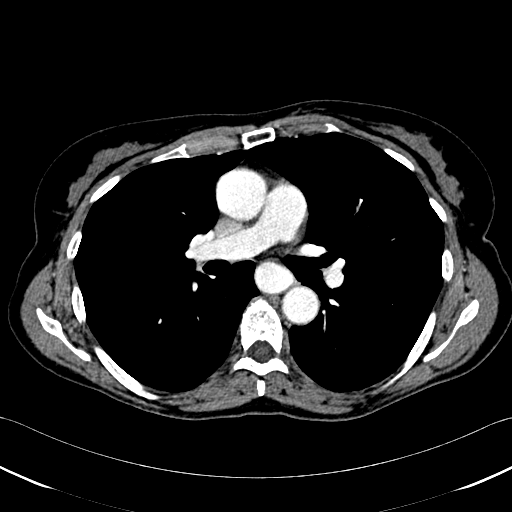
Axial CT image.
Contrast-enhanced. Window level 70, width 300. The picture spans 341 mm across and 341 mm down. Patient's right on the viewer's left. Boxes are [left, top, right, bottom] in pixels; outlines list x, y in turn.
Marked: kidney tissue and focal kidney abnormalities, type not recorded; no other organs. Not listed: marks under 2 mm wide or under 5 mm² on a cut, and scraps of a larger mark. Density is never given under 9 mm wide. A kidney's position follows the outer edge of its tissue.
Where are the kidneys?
The slice lies above the level of the kidneys, by roughly 12 cm; no kidney tissue is cut.
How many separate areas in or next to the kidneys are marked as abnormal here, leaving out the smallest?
None.